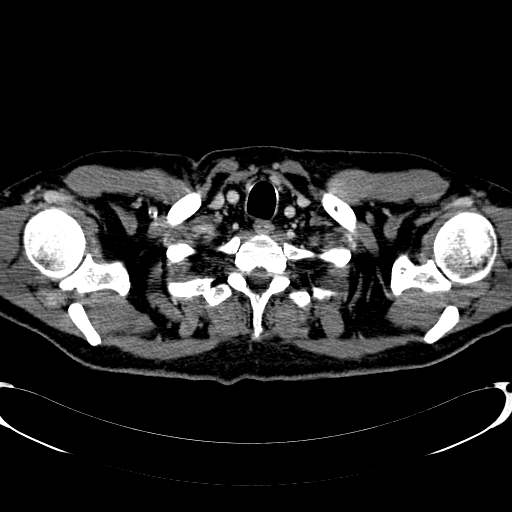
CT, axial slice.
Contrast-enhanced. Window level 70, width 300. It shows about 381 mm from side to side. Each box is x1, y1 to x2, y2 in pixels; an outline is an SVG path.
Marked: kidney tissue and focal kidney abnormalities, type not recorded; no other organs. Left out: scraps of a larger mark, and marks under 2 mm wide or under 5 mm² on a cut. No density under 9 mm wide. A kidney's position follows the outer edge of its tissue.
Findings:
This slice is about 24 cm above the level of the kidneys and shows no kidney.